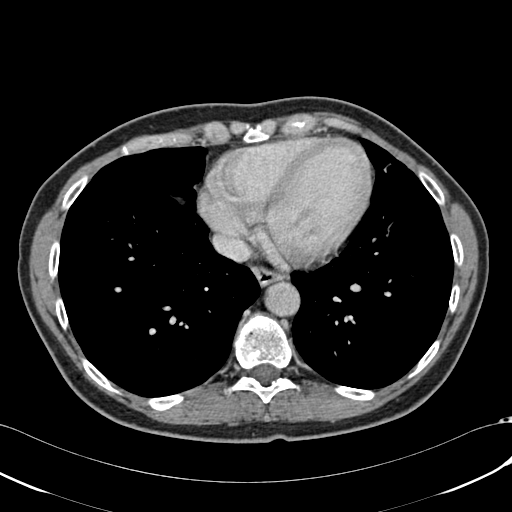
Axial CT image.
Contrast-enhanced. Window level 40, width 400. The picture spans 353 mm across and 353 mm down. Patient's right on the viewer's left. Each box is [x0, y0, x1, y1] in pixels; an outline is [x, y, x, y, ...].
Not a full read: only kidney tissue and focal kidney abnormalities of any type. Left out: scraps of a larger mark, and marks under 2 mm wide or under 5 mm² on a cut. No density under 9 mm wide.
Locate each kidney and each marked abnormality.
This slice is roughly 7 cm above the level of the kidneys and shows no kidney.